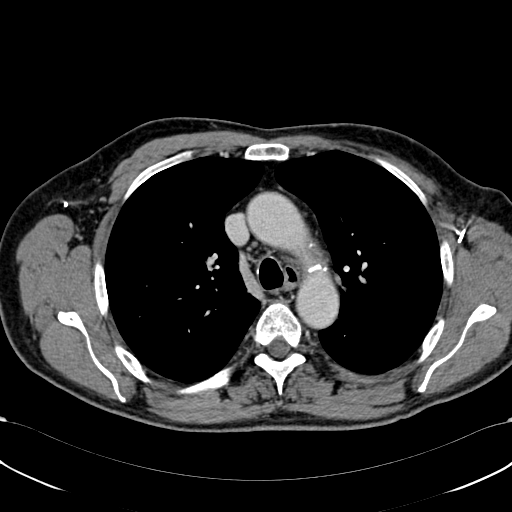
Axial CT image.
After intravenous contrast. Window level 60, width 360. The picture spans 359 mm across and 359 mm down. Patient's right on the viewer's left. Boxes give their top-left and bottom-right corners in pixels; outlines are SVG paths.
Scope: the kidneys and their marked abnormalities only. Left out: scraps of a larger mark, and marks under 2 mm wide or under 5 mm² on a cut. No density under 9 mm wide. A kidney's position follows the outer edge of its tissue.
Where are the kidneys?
No kidney is on this slice, which lies roughly 20 cm above the level of the kidneys.
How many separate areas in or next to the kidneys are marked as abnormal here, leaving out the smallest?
None.